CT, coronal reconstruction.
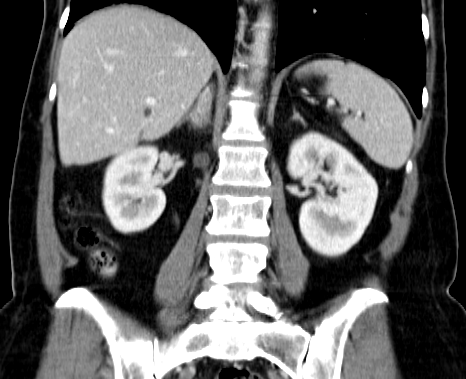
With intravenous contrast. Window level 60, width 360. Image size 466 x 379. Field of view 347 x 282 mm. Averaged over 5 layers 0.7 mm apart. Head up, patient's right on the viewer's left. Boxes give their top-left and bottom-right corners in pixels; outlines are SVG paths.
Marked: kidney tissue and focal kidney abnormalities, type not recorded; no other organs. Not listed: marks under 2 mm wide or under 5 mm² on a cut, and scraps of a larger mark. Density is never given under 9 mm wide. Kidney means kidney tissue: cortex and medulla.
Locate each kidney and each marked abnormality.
Right kidney tissue: outline M146 146L154 147L158 151L157 161L152 171L151 184L161 189L165 194V207L157 221L148 229L135 234H125L117 230L112 224L104 206L105 176L111 162L119 154L130 149Z. Left kidney tissue: outline M307 133H319L342 145L364 166L378 184L377 202L374 207L372 217L364 233L361 236V238L348 251L338 256L330 257L314 250L304 238L299 225V214L302 205L306 201L315 199L318 196L329 201H331L337 196L339 191L344 190H339L338 187L335 185H328L319 175H309L302 178H294L291 176L288 169L291 147L295 141Z.
No lesion is recorded in either kidney on this cut.